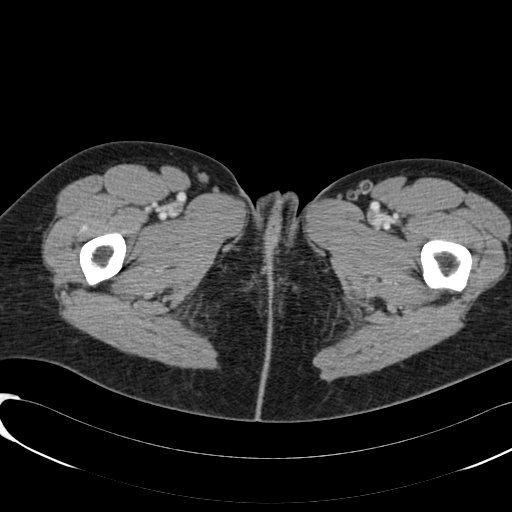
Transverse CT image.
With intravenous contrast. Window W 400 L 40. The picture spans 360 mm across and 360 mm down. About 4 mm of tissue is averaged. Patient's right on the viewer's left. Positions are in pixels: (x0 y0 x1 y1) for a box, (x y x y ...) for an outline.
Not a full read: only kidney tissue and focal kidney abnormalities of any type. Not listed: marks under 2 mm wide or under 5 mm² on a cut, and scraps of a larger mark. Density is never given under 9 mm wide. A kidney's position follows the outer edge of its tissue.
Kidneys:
This slice is roughly 23 cm below the level of the kidneys and shows no kidney.